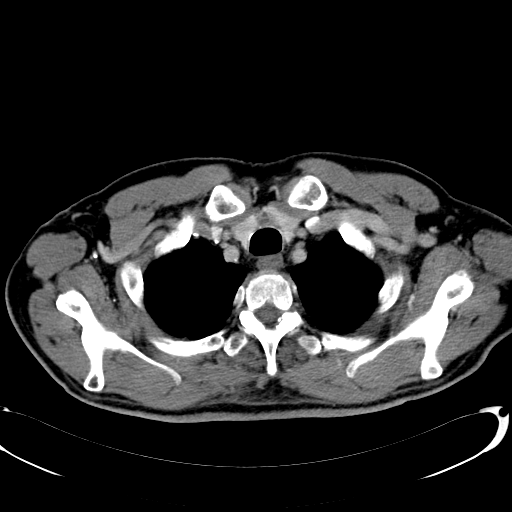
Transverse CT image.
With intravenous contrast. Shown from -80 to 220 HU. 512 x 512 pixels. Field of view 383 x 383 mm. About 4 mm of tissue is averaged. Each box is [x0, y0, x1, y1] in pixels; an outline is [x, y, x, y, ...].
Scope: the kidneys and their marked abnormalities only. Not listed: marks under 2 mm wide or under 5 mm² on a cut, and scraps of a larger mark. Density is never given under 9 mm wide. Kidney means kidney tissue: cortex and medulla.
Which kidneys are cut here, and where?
The slice lies above the level of the kidneys, by about 28 cm; no kidney tissue is cut.
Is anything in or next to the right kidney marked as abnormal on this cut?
No.
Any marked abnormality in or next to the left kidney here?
No.